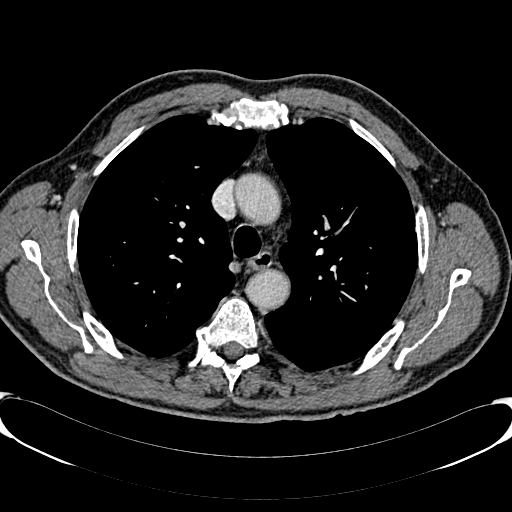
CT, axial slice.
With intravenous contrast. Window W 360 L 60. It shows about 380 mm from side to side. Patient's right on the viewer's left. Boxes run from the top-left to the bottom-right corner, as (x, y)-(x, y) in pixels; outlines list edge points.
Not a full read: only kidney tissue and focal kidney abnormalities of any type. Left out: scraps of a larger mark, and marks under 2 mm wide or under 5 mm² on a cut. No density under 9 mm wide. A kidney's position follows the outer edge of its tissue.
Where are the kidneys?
The slice lies above the level of the kidneys, by about 19 cm; no kidney tissue is cut.
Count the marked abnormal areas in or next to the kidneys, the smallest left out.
None.